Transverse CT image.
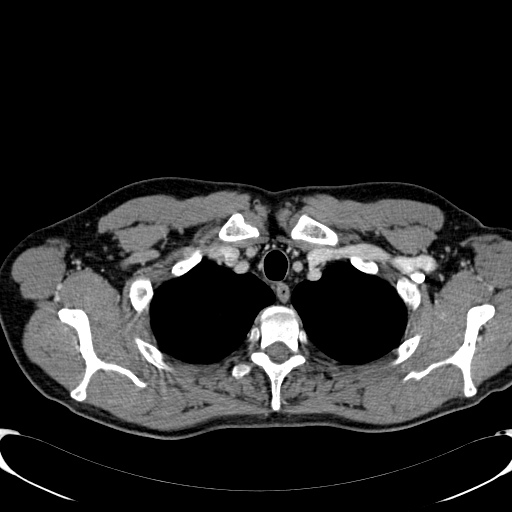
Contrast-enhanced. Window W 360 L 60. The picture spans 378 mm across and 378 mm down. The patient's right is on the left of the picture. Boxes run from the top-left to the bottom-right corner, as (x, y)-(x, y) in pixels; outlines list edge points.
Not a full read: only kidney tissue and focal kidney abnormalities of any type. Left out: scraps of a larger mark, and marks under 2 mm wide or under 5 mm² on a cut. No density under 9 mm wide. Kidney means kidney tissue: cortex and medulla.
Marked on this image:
The slice lies above the level of the kidney, by about 26 cm; no kidney tissue is cut.